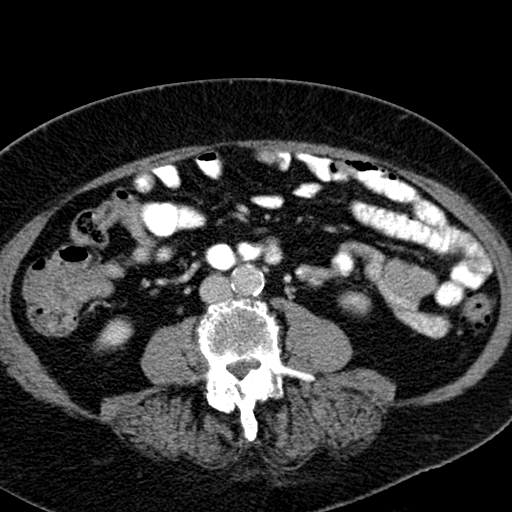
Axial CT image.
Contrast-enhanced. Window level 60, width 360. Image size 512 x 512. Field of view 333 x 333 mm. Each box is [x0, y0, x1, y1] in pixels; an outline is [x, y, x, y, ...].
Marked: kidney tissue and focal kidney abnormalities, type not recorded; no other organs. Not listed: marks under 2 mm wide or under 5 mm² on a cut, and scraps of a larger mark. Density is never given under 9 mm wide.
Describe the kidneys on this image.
Right kidney tissue: outline [117, 318, 123, 318, 124, 320, 128, 321, 131, 324, 132, 332, 131, 335, 129, 336, 128, 340, 125, 343, 122, 344, 121, 346, 100, 347, 100, 345, 98, 344, 98, 340, 100, 339, 101, 332, 105, 330, 106, 326, 111, 321, 116, 320], at the level of its lower pole. Left kidney tissue: outline [347, 292, 355, 292, 356, 294, 363, 294, 369, 300, 369, 309, 367, 310, 366, 314, 357, 314, 356, 312, 351, 311, 350, 309, 344, 308, 343, 305, 340, 303, 340, 297, 341, 295, 346, 294], at the level of its lower pole.
No abnormality is recorded in either kidney on this cut.